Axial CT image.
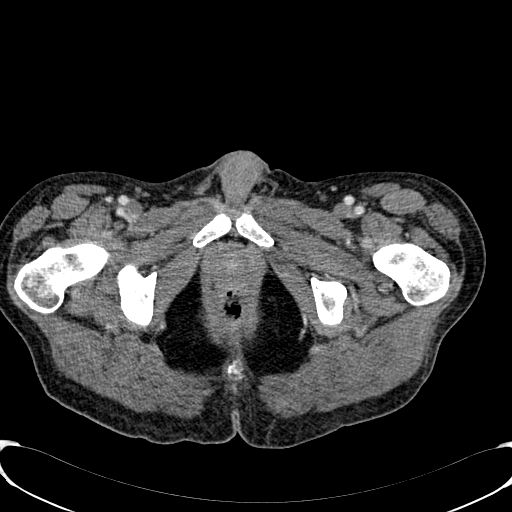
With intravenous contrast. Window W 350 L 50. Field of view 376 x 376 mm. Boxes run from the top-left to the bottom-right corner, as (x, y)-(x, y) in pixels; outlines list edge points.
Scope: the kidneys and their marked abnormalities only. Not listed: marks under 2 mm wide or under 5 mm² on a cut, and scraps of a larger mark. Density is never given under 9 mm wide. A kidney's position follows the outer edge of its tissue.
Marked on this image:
The slice lies below the level of the kidneys, by about 19 cm; no kidney tissue is cut.